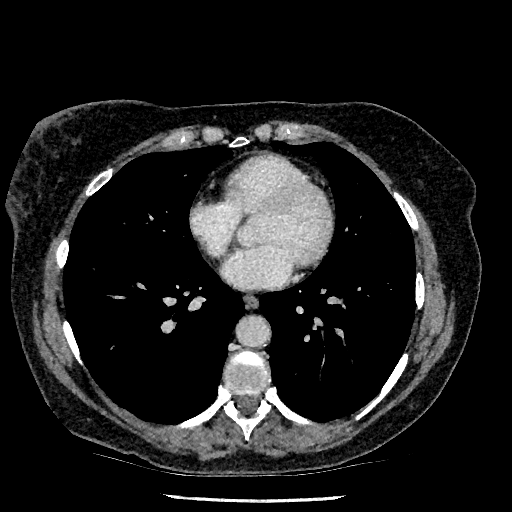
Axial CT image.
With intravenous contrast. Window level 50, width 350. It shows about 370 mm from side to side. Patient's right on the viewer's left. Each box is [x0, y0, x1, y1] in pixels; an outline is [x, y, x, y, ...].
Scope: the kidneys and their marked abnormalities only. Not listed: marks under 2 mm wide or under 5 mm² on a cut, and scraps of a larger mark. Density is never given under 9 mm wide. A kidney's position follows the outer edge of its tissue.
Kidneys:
The slice lies above the level of the kidneys, by about 10 cm; no kidney tissue is cut.